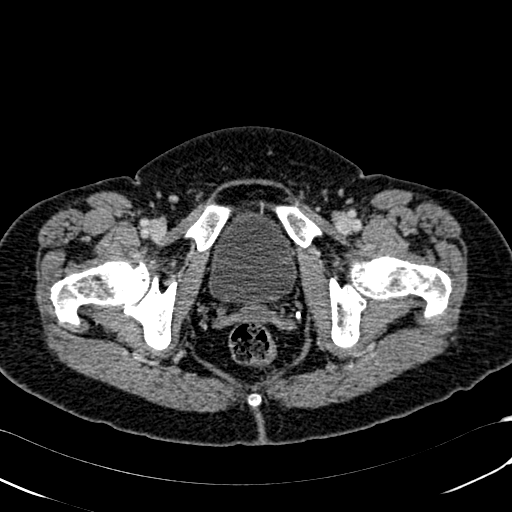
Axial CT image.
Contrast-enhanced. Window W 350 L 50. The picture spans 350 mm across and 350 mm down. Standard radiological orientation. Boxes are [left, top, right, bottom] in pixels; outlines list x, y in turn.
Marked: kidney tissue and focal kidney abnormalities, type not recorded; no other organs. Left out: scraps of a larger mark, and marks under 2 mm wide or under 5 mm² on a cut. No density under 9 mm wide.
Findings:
No kidney is on this slice, which lies about 17 cm below the level of the kidneys.